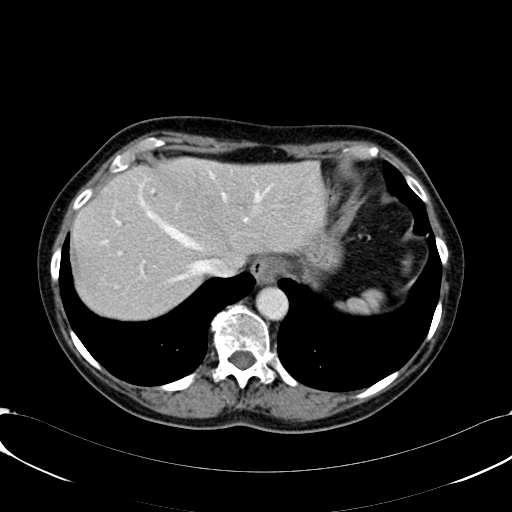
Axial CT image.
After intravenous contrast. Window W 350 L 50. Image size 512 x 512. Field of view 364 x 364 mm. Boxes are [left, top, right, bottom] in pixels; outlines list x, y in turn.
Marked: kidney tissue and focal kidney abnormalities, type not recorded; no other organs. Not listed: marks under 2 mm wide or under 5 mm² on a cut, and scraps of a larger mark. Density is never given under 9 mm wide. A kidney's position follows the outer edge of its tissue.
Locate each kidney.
No kidney is on this slice, which lies roughly 5 cm above the level of the kidneys.
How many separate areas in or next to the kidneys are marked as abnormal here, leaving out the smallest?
None.